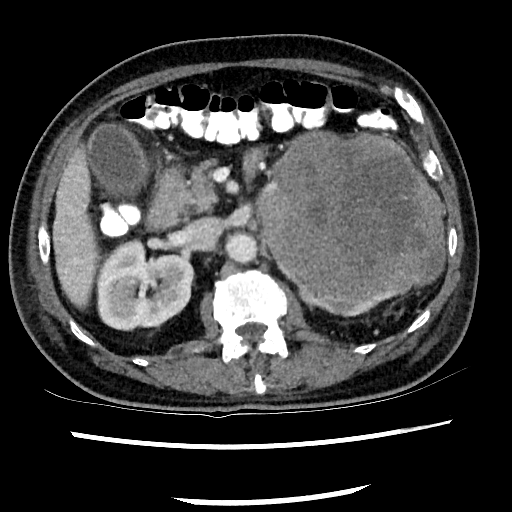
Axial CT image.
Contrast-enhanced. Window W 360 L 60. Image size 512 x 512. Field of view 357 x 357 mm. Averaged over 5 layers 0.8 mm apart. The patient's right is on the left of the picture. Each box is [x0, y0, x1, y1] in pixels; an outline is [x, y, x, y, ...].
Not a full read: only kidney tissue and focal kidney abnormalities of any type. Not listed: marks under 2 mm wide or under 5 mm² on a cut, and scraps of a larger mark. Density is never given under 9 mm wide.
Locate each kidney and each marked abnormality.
Right kidney [97, 239, 196, 332]. Left kidney tissue: outline [298, 288, 303, 292, 310, 295, 316, 301, 327, 305, 333, 310, 344, 311, 348, 309, 358, 308, 377, 300, 380, 300, 381, 304, 377, 306, 376, 308, 373, 308, 355, 316, 340, 316, 331, 314, 324, 309, 301, 298, 298, 295, 297, 291].
142 by 126 mm focal lesion of the left kidney, outline [311, 132, 322, 132, 335, 136, 352, 136, 359, 134, 390, 135, 387, 138, 394, 141, 407, 152, 412, 159, 423, 183, 438, 199, 440, 195, 443, 237, 445, 239, 446, 244, 446, 266, 444, 273, 441, 273, 441, 277, 439, 279, 425, 284, 414, 285, 406, 292, 391, 298, 378, 300, 359, 308, 339, 311, 330, 309, 326, 305, 315, 301, 309, 295, 302, 292, 280, 270, 271, 252, 268, 241, 262, 231, 261, 206, 263, 201, 263, 191, 267, 185, 267, 174, 271, 166, 278, 158, 289, 149, 294, 140, 304, 134]; about 50 HU inside, darker than the nearby kidney tissue (about 80 HU).
No focal abnormality is marked in the right kidney on this image.